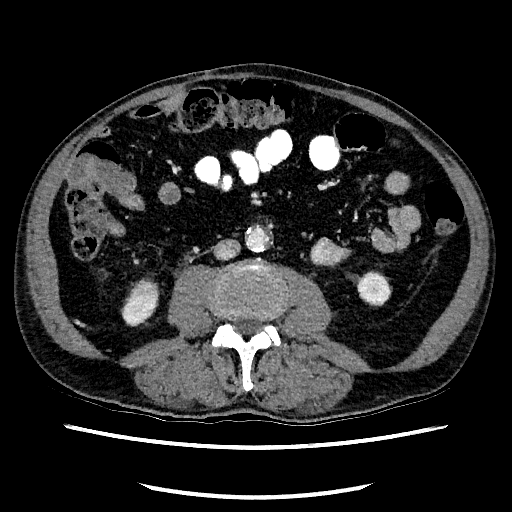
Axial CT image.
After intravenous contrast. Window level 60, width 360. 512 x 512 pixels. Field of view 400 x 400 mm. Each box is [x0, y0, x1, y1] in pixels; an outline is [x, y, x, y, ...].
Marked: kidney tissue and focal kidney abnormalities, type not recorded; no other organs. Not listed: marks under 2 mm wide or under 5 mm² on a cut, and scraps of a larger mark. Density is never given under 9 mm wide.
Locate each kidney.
The right renal parenchyma is at [121, 280, 162, 328]; the slice crosses its lower third. Left kidney tissue: [355, 268, 394, 308], cut through its lower third.
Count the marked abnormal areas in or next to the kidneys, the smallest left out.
None.
No abnormality is recorded in either kidney on this cut.